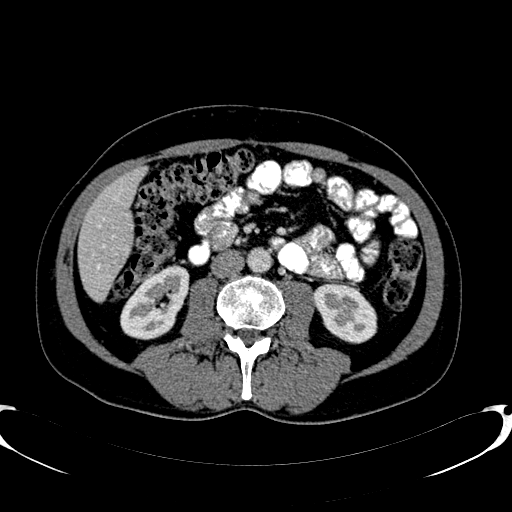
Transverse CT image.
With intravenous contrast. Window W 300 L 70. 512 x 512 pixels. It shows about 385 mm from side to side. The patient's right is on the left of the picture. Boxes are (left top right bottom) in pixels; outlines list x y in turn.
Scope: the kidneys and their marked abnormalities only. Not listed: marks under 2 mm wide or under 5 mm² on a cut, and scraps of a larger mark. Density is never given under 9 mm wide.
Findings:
Right kidney tissue: outline (172 266 183 267 187 270 189 274 189 291 184 299 181 310 179 310 176 316 176 323 168 331 154 338 137 338 130 336 126 332 124 333 121 328 120 317 121 312 123 311 126 303 150 277). Left kidney tissue: outline (330 283 349 286 357 290 362 294 373 308 377 319 377 331 367 341 361 344 347 342 332 335 326 329 323 318 318 308 316 310 314 293 316 289 320 286); the slice crosses its lower pole.
No lesion is recorded in either kidney on this cut.